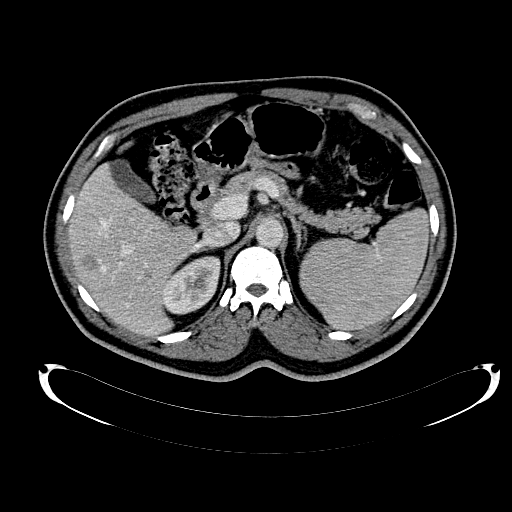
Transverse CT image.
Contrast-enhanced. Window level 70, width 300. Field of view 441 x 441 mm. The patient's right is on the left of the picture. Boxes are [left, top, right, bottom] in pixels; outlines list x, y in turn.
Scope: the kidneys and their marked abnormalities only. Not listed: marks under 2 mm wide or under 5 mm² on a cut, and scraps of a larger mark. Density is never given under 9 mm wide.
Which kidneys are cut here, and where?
Right kidney tissue: outline [204, 257, 217, 258, 220, 262, 219, 281, 217, 282, 217, 286, 211, 299, 202, 307, 187, 313, 183, 313, 182, 315, 172, 312, 167, 308, 167, 306, 163, 302, 163, 289, 166, 282, 174, 273, 177, 272, 183, 266, 188, 264, 189, 262], cut through its upper pole. No left kidney on this image.
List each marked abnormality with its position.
No focal abnormality is marked in the right kidney on this image.